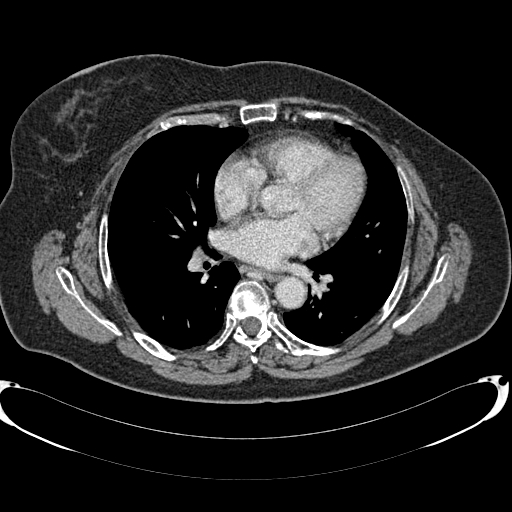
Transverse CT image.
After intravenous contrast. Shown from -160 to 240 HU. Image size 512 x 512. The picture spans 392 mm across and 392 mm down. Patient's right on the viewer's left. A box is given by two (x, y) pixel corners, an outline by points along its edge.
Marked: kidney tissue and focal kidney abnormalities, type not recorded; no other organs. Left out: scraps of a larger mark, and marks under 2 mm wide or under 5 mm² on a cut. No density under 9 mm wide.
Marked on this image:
The slice lies above the level of the kidneys, by roughly 11 cm; no kidney tissue is cut.